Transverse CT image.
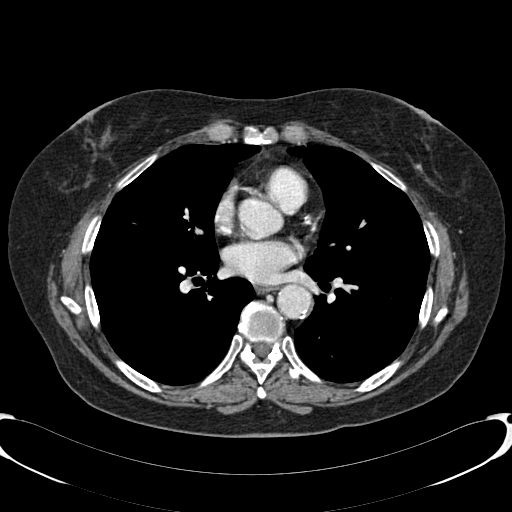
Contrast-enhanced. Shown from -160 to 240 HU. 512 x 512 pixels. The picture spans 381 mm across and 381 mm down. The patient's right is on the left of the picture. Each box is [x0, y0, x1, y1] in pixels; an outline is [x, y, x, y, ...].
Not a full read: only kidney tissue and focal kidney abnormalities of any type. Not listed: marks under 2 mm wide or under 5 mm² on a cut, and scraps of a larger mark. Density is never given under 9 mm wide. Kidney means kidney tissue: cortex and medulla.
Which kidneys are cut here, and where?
This slice is roughly 11 cm above the level of the kidney and shows no kidney.
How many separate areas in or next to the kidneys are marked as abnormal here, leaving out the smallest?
None.